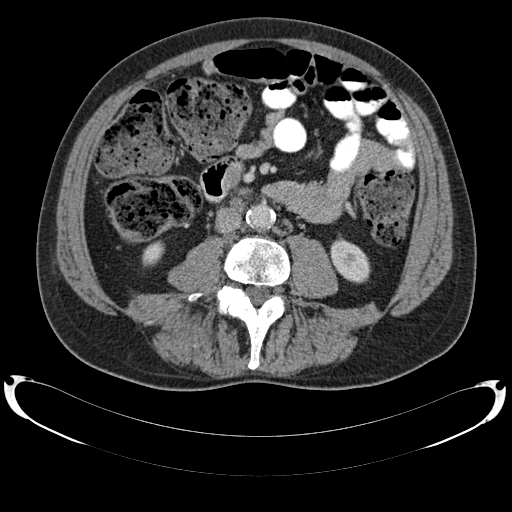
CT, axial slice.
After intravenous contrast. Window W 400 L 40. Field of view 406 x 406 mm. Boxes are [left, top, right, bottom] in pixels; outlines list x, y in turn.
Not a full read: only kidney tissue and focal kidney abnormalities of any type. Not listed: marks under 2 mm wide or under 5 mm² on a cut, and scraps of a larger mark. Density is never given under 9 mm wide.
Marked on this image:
Right kidney tissue: outline [154, 242, 161, 242, 163, 244, 163, 254, 159, 261, 155, 265, 148, 266, 143, 261, 143, 254, 146, 248]; the slice crosses its lower third. Left kidney tissue: outline [339, 241, 347, 241, 357, 246, 368, 259, 370, 264, 370, 276, 365, 282, 354, 283, 342, 277, 333, 266, 331, 247, 334, 243], at the level of its lower third.
No focal abnormality is marked in either kidney on this image.